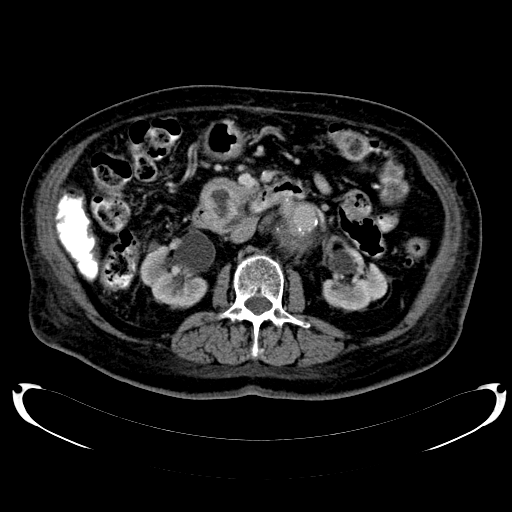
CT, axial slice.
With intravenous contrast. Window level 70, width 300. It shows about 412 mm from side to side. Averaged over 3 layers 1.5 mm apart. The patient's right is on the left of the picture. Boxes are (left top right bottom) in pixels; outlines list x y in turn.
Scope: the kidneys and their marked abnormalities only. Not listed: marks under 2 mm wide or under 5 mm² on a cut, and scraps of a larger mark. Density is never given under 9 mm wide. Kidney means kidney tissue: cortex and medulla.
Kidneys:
The right renal parenchyma is at (139 244 208 309), cut through its interpolar region. Left kidney tissue: (321 261 390 313); the slice crosses its interpolar region.
The right kidney has an abnormality of 1.4 x 0.9 cm, anterior part, at (145 238 163 254); about 30 HU inside, darker than the nearby kidney tissue (about 105 HU). 1.2 x 0.6 cm abnormality of the right kidney, at (170 284 184 297). The left kidney has an abnormality of 0.6 x 0.5 cm, medial part, at (330 283 339 291). Abnormality of the left kidney, lateral part, 0.7 x 0.6 cm, at (385 275 393 284).